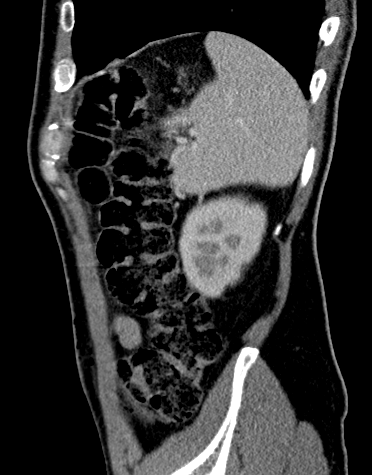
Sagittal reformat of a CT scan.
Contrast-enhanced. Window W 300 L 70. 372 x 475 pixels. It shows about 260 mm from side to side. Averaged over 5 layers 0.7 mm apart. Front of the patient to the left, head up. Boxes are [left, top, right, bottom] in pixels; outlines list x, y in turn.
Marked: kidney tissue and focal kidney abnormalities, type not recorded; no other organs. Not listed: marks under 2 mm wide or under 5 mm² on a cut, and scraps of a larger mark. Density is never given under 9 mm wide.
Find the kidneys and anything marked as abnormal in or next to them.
Left kidney [177, 193, 270, 301].
No focal abnormality is marked in the left kidney on this image.